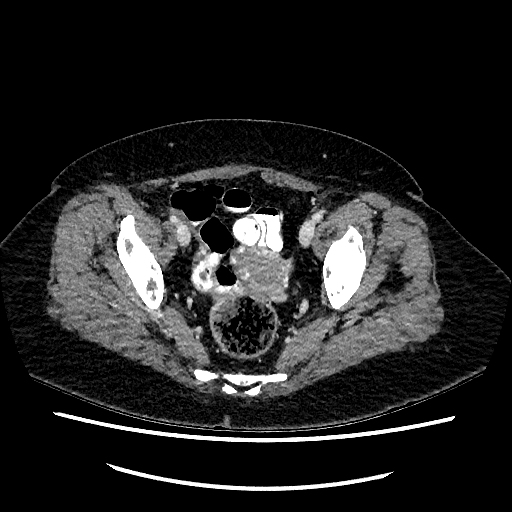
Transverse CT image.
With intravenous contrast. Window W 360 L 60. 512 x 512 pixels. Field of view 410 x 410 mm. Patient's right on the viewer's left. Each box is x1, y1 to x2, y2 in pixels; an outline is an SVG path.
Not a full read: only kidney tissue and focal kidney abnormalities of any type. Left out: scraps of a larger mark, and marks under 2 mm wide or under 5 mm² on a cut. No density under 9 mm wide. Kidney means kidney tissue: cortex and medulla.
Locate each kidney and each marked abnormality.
This slice is roughly 9 cm below the level of the kidneys and shows no kidney.